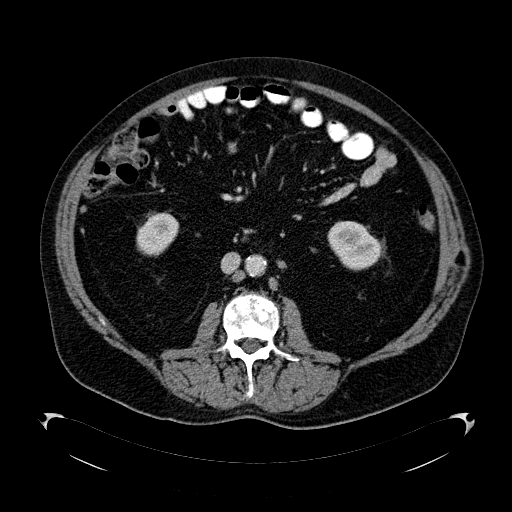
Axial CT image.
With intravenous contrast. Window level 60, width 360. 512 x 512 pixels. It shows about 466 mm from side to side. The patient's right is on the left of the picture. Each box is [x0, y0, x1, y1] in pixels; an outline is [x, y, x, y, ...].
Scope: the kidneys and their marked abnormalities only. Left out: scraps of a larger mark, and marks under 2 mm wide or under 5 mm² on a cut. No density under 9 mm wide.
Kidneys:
Right kidney tissue: [135, 211, 181, 258]. The left renal parenchyma is at [327, 219, 383, 271].
The left kidney shows no marked lesion here.